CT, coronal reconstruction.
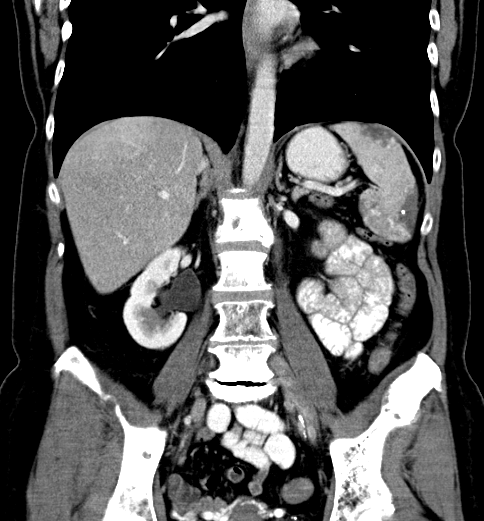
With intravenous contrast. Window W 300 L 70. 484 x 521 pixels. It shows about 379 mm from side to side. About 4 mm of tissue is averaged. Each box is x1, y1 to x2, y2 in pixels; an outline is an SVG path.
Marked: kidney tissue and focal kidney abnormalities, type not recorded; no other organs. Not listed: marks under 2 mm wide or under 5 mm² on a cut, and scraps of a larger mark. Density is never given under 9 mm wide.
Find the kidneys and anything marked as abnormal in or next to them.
Right kidney tissue: x1=122 y1=246 x2=189 y2=350. The left kidney is not seen on this cut.
No abnormality is recorded in the right kidney on this cut.